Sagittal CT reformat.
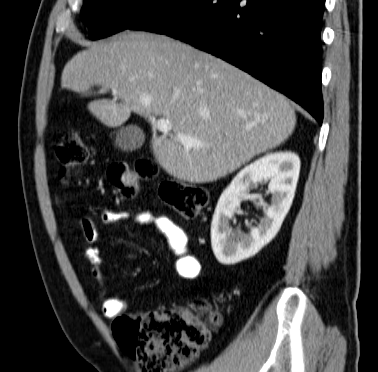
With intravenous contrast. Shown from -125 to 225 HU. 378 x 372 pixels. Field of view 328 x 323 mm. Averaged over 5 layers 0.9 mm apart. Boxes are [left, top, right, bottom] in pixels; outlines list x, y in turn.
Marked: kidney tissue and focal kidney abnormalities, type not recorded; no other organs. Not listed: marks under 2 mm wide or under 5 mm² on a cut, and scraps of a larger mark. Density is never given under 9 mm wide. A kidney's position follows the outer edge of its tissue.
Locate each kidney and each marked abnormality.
Right kidney tissue: outline [286, 151, 297, 154, 300, 158, 301, 167, 293, 202, 281, 228, 273, 240, 253, 257, 235, 264, 225, 265, 221, 263, 216, 259, 210, 242, 211, 222, 213, 213, 220, 196, 232, 181, 235, 175, 250, 163, 261, 156, 269, 153].
No lesion is recorded in the right kidney on this cut.